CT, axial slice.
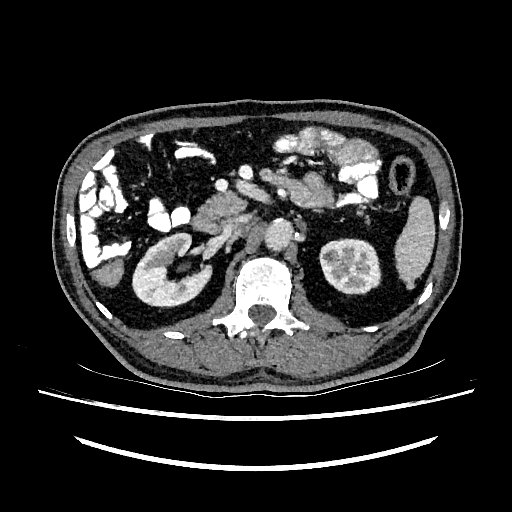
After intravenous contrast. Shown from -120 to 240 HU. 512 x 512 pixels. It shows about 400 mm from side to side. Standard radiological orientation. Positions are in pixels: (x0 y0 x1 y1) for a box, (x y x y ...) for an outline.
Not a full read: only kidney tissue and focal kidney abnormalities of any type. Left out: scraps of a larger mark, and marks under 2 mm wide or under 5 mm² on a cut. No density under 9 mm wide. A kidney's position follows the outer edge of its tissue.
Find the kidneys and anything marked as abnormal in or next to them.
Right kidney tissue: (130 231 215 309); the slice crosses its interpolar region. The left renal parenchyma is at (318 237 384 298); the slice crosses its upper pole.
No lesion is recorded in either kidney on this cut.